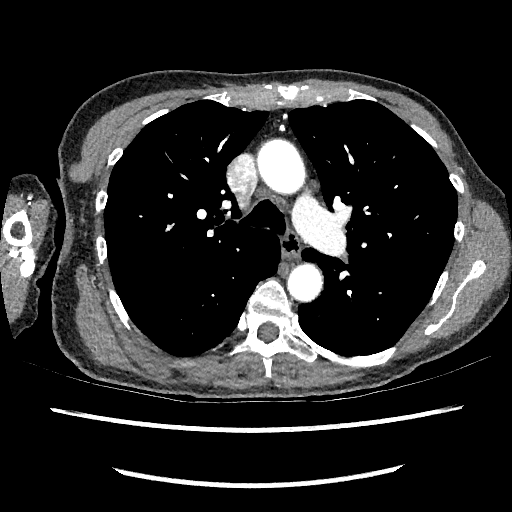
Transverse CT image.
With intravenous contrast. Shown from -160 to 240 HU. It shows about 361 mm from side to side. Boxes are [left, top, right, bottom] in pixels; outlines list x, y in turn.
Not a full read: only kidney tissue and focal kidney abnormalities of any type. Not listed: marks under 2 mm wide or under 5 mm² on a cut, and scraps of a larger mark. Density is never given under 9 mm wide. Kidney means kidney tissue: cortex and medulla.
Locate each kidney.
This slice is roughly 13 cm above the level of the kidneys and shows no kidney.
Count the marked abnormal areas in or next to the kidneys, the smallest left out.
None.